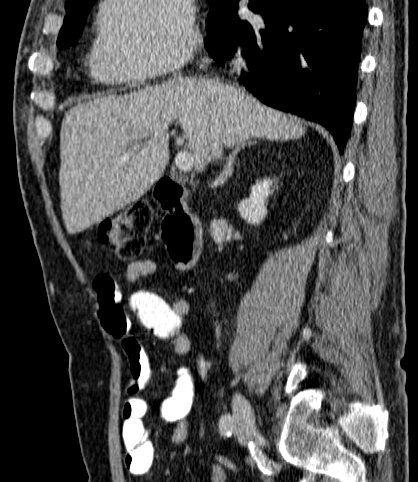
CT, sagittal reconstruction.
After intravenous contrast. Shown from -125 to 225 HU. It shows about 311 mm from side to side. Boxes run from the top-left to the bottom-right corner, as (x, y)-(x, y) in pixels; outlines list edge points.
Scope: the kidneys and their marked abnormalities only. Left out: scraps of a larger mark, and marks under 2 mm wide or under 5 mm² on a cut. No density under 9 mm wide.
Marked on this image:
Right kidney (236, 177)-(272, 226).
No focal abnormality is marked in the right kidney on this image.